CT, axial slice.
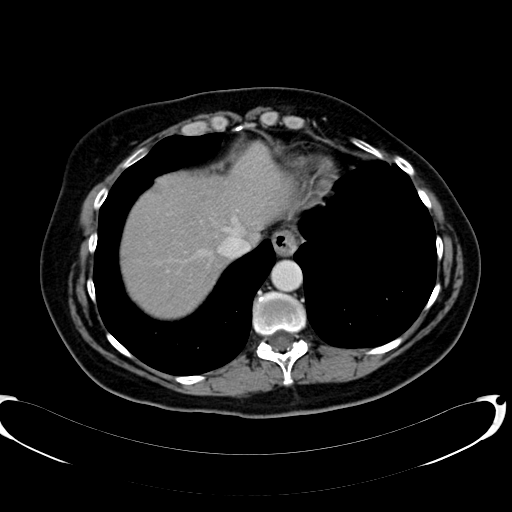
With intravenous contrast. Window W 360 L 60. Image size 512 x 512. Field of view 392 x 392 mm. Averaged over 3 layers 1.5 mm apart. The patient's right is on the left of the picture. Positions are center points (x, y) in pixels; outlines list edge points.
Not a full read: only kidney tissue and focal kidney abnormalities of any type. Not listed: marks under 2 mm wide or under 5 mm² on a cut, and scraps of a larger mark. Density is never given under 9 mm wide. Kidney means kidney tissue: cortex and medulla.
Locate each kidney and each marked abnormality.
No kidney is on this slice, which lies roughly 4 cm above the level of the kidneys.